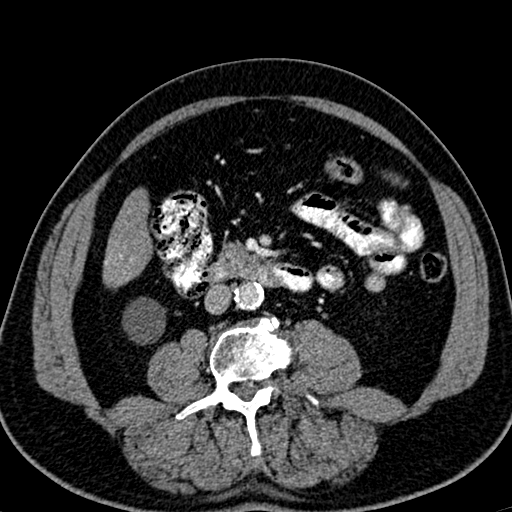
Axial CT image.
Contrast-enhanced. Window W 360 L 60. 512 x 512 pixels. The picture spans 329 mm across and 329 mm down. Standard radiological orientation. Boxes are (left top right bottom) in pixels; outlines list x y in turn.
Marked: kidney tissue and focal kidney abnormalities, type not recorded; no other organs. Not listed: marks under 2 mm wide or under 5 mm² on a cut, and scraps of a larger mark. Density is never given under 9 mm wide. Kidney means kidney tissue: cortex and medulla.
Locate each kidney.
No right kidney tissue is outlined on this cut, only the focal lesion. The left kidney is not seen on this cut.
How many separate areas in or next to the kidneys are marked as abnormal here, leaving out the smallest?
One.
- The right kidney has a focal lesion of 30 x 28 mm, outline (141 298 146 298 158 304 165 314 165 327 163 333 155 342 149 345 136 343 129 337 128 333 123 327 124 311 128 306); attenuation near 15 HU, near water density.